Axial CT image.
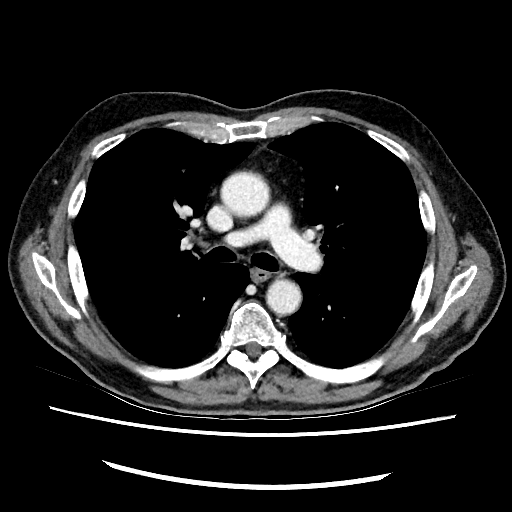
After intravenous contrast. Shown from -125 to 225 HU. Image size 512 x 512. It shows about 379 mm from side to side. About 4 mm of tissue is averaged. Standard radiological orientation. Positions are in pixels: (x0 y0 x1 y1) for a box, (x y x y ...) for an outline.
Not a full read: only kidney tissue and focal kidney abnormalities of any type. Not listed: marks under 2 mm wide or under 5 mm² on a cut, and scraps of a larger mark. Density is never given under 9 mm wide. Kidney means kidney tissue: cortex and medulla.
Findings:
The slice lies above the level of the kidneys, by roughly 17 cm; no kidney tissue is cut.